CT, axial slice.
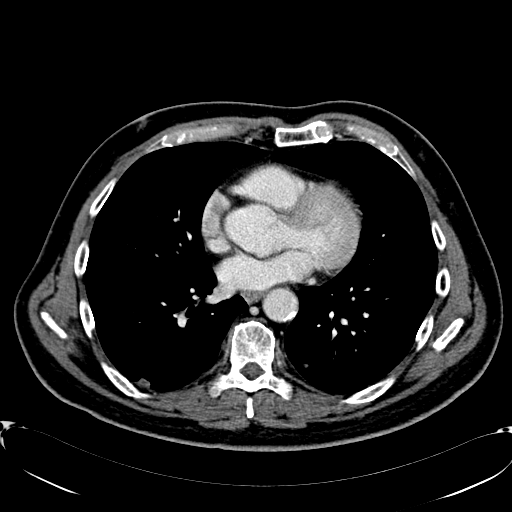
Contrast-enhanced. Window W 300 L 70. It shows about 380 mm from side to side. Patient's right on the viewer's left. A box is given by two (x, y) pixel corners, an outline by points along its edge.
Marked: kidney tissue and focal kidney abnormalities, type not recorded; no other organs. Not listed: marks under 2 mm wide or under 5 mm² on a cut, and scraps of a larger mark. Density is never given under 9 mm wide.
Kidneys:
No kidney is on this slice, which lies about 11 cm above the level of the kidney.